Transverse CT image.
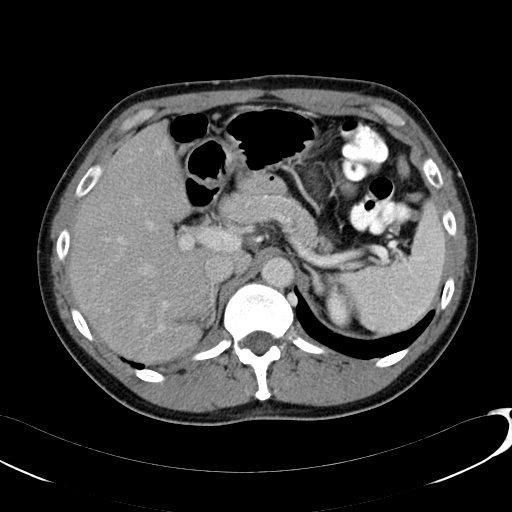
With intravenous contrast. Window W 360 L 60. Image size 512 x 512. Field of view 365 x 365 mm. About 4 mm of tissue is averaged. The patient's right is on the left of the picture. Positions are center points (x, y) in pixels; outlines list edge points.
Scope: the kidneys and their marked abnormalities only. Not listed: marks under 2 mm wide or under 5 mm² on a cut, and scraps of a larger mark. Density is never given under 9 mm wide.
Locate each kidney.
The right kidney ends at about this level. Left kidney tissue: outline (331, 289) (338, 289) (338, 291) (344, 296) (346, 302) (349, 304) (349, 308) (351, 309) (351, 321) (349, 322) (349, 324) (346, 327) (338, 327) (337, 325) (332, 323) (330, 317) (328, 316) (327, 296), cut through its upper pole.
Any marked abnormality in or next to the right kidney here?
No.
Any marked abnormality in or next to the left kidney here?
No. No focal abnormality is marked in the left kidney on this image.